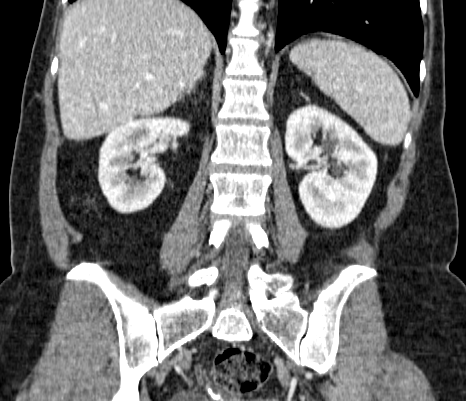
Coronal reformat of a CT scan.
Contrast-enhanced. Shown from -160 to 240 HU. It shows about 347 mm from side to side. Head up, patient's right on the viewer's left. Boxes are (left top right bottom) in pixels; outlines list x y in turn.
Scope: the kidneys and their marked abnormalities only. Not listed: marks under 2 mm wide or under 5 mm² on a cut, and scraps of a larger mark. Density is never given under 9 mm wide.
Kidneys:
Right kidney tissue: (97 117 191 216). Left kidney (283 103 380 230).
No focal abnormality is marked in either kidney on this image.